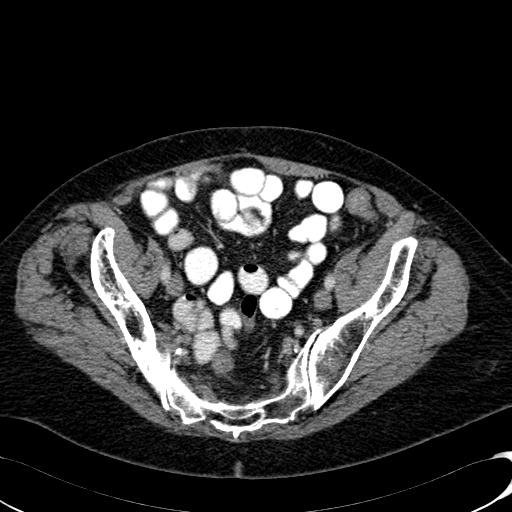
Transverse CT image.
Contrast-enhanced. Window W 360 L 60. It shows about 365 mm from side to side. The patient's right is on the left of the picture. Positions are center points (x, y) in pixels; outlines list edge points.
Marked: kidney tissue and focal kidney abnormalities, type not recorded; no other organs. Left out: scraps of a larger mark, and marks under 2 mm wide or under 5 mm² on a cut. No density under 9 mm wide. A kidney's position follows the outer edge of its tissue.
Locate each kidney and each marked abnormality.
The slice lies below the level of the kidneys, by roughly 8 cm; no kidney tissue is cut.